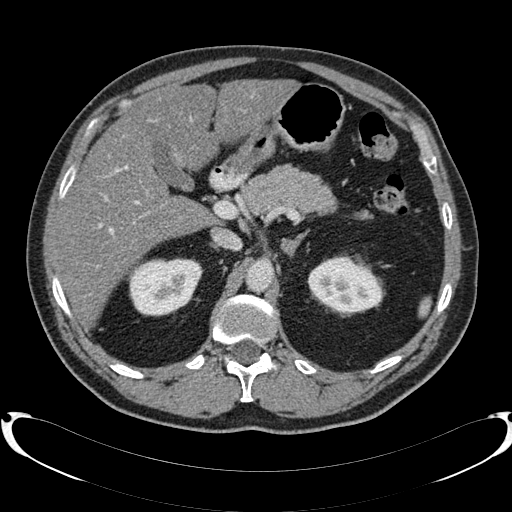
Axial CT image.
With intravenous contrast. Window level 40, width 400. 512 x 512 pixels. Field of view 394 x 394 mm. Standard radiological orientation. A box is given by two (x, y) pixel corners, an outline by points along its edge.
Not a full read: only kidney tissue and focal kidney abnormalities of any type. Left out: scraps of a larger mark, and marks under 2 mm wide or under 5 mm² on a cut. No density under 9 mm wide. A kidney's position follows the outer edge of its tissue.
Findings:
Right kidney (128, 256)-(203, 318); the slice crosses its upper pole. Left kidney (306, 256)-(383, 315); the slice crosses its upper pole.
No focal abnormality is marked in either kidney on this image.